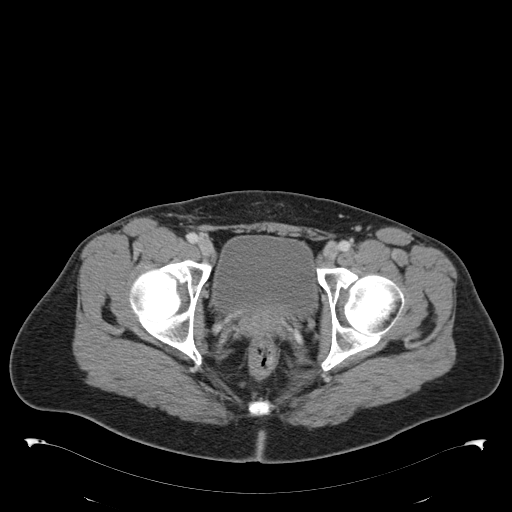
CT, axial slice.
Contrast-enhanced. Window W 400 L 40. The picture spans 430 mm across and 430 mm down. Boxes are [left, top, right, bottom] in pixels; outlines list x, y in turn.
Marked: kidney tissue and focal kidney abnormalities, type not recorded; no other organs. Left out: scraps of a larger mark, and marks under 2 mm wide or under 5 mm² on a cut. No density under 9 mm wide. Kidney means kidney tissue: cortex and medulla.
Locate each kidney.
The slice lies below the level of the kidneys, by about 20 cm; no kidney tissue is cut.
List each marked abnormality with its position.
None.